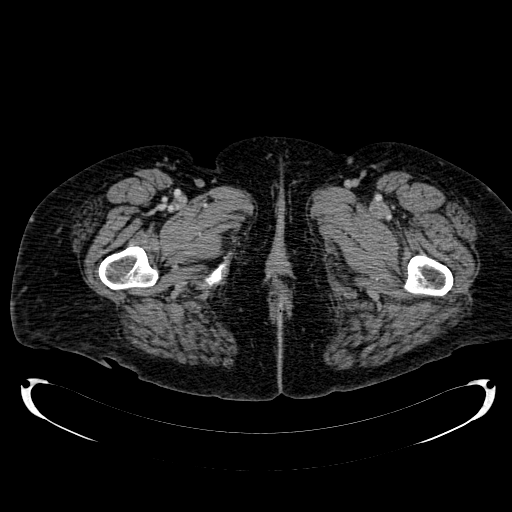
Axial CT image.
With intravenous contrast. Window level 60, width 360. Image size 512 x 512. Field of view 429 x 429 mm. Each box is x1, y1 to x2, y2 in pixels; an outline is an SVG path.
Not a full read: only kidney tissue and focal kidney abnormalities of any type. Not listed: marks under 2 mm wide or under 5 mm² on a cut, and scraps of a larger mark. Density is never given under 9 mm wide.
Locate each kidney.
The slice lies below the level of the kidney, by roughly 23 cm; no kidney tissue is cut.
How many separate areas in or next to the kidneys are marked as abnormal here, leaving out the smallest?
None.